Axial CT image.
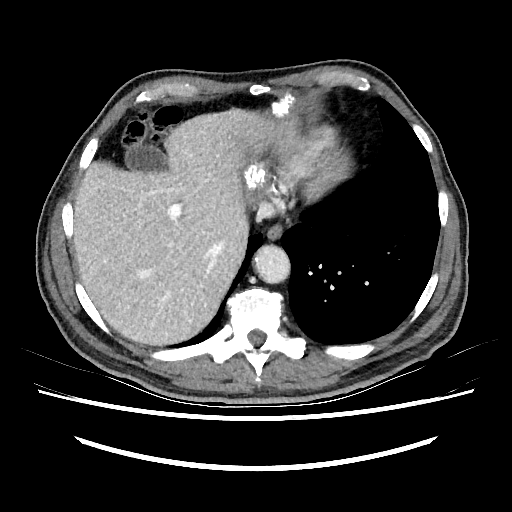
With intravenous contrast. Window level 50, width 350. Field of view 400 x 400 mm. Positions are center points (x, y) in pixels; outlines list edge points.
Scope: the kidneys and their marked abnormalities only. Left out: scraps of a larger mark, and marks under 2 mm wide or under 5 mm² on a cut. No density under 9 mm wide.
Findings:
This slice is roughly 4 cm above the level of the kidneys and shows no kidney.